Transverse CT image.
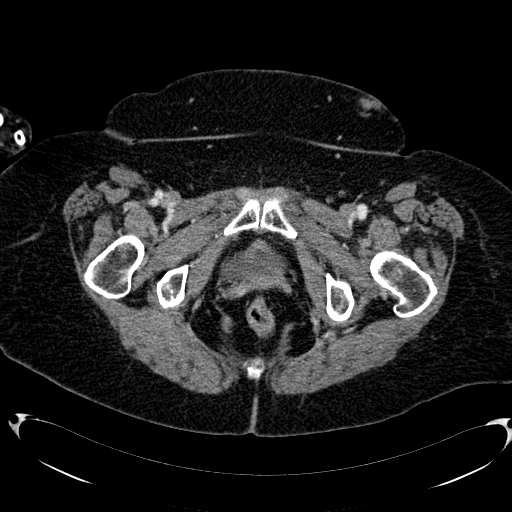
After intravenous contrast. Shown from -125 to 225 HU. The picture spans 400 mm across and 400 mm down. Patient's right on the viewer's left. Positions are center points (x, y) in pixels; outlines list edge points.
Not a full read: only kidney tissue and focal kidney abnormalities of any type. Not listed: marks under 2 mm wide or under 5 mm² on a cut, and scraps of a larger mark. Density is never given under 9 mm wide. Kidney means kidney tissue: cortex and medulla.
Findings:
No kidney is on this slice, which lies about 15 cm below the level of the kidneys.